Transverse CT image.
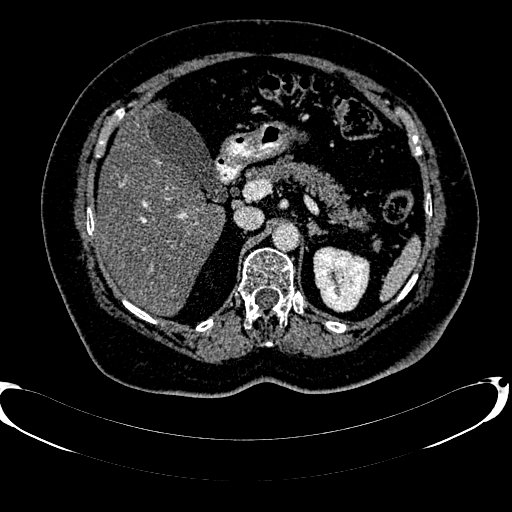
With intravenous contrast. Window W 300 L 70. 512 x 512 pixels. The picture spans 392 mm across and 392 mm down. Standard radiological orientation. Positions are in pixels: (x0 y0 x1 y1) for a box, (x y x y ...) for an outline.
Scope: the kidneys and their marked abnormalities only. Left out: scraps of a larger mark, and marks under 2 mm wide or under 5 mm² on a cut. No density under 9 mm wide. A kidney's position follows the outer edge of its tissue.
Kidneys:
The right kidney ends at about this level. The left renal parenchyma is at (312 246 372 314); the slice crosses its upper pole.
The left kidney shows no marked focal abnormality here.